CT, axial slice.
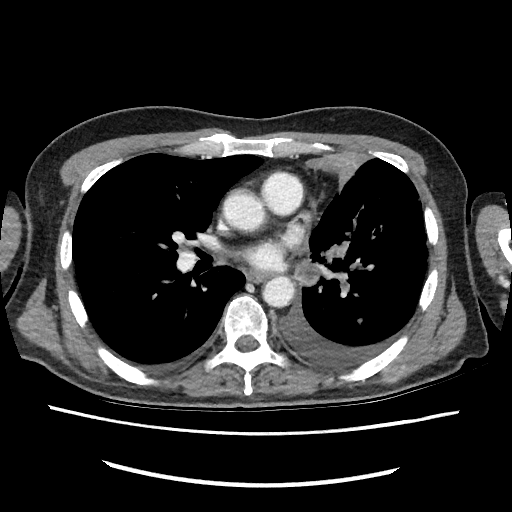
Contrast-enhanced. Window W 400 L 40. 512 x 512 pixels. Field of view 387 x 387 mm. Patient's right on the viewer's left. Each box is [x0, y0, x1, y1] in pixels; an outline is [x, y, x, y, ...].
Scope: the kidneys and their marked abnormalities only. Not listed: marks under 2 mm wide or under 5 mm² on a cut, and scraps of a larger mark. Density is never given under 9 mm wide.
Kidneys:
The slice lies above the level of the kidney, by about 14 cm; no kidney tissue is cut.